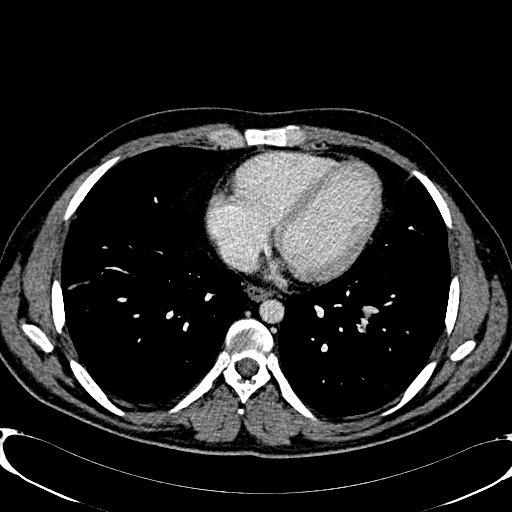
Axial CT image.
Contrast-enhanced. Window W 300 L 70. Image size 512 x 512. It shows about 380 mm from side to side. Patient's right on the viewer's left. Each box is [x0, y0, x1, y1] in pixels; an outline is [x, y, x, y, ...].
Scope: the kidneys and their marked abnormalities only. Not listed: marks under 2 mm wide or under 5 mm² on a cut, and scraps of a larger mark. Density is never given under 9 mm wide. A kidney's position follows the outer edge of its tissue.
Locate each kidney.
No kidney is on this slice, which lies about 8 cm above the level of the kidneys.
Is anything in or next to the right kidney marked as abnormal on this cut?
No.
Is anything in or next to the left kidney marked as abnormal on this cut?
No.